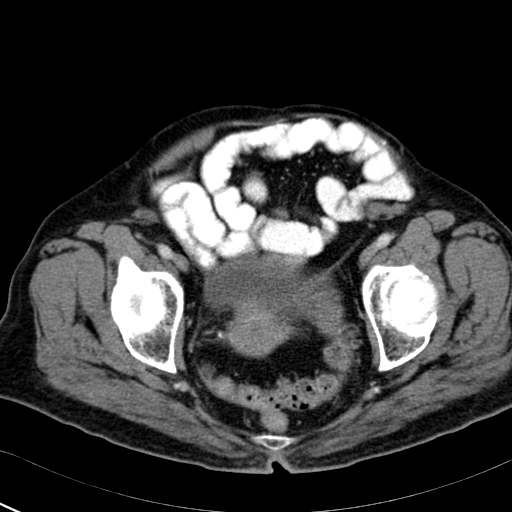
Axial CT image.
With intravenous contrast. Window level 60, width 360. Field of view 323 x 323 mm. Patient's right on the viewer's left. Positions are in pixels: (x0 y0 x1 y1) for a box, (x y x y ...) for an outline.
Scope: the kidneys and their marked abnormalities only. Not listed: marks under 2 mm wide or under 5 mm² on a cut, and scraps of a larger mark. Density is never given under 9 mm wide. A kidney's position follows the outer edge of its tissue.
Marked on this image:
No kidney is on this slice, which lies roughly 14 cm below the level of the kidneys.